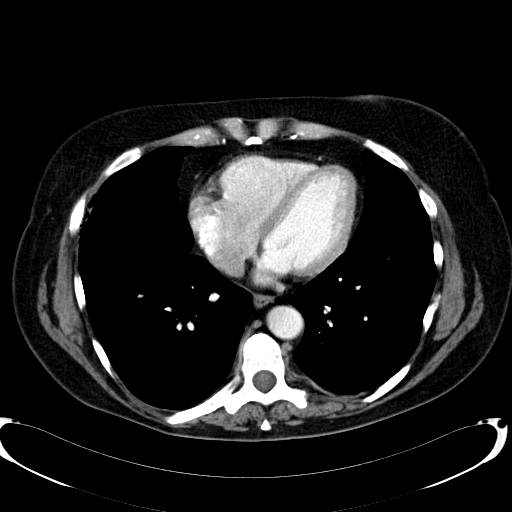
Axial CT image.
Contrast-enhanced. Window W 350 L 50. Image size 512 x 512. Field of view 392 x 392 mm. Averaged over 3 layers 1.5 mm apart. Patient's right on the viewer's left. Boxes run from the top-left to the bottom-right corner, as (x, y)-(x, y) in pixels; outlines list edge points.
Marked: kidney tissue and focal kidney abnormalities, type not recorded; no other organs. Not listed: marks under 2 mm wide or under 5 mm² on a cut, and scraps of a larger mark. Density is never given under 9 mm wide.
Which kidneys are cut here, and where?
The slice lies above the level of the kidneys, by about 11 cm; no kidney tissue is cut.
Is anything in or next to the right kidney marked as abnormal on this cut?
No.
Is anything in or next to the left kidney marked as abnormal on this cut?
No.